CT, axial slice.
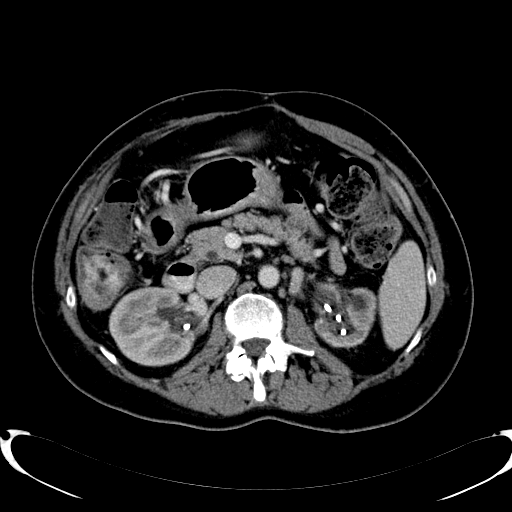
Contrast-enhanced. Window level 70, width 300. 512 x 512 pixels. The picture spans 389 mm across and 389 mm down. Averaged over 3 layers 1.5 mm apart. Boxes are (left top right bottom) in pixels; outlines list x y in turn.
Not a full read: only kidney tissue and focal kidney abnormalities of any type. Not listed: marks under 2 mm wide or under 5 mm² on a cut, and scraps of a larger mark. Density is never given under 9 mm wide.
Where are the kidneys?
Right kidney (107 285 196 370), cut through its middle third. The left renal parenchyma is at (313 286 377 349); the slice crosses its middle third.
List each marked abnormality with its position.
No focal abnormality is marked in either kidney on this image.